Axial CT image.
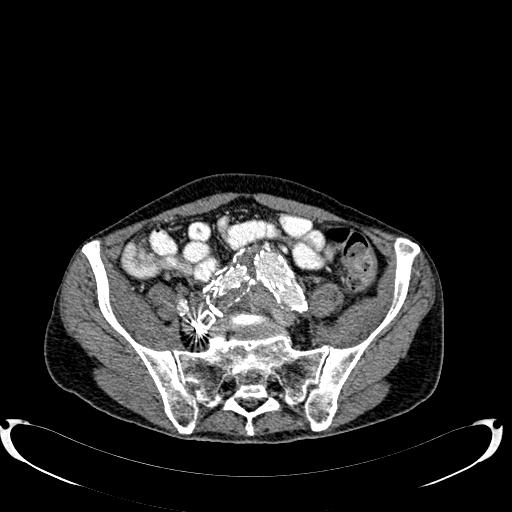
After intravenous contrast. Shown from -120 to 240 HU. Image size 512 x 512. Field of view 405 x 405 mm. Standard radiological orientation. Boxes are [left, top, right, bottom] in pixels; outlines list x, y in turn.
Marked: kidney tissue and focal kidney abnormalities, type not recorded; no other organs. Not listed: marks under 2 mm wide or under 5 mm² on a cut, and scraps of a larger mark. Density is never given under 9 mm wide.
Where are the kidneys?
This slice is roughly 6 cm below the level of the kidney and shows no kidney.
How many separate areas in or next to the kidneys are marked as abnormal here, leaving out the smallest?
None.